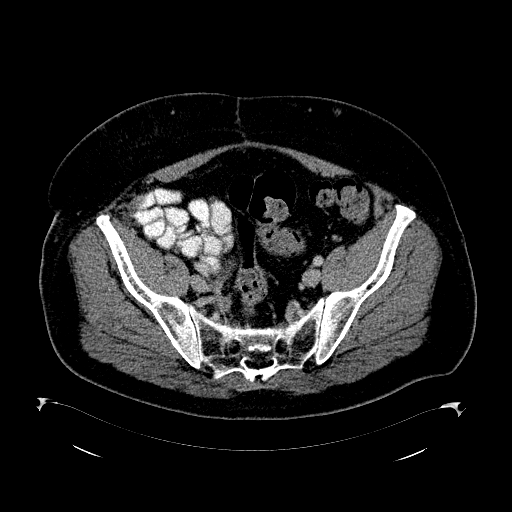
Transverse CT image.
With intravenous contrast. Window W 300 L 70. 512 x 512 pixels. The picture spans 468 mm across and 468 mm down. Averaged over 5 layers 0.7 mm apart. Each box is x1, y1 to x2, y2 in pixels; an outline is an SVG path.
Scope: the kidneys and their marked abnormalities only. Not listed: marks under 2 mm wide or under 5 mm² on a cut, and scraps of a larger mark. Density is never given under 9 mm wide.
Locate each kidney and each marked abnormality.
No kidney is on this slice, which lies about 14 cm below the level of the kidneys.